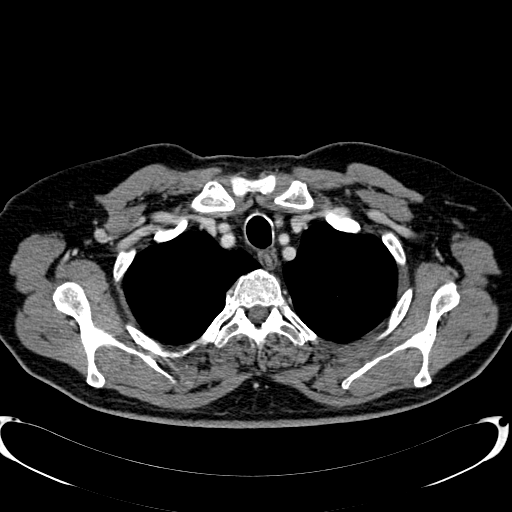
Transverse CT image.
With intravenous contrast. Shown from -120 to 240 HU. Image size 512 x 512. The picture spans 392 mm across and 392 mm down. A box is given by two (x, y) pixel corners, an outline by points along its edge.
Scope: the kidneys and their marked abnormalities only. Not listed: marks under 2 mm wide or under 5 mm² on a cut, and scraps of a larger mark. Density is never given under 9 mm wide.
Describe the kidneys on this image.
This slice is roughly 24 cm above the level of the kidneys and shows no kidney.